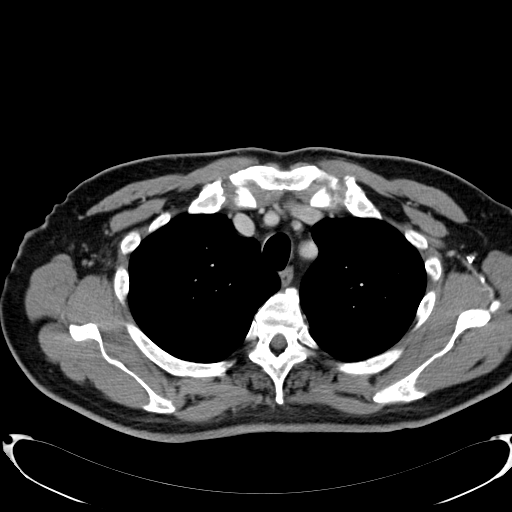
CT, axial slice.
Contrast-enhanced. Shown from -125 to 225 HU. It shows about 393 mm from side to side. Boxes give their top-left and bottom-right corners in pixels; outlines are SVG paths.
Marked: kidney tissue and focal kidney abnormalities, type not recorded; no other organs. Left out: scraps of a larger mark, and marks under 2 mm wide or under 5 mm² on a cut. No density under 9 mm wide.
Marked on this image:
This slice is roughly 24 cm above the level of the kidneys and shows no kidney.